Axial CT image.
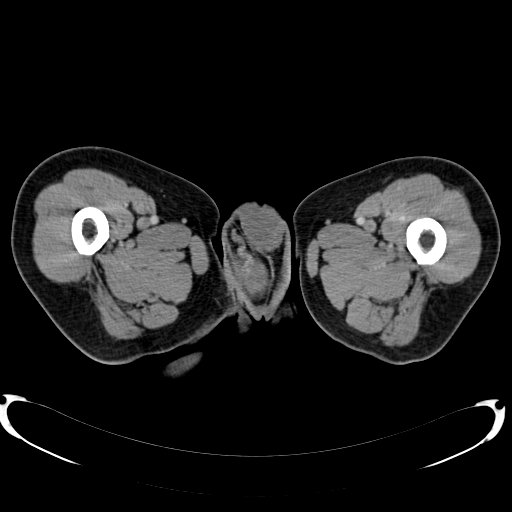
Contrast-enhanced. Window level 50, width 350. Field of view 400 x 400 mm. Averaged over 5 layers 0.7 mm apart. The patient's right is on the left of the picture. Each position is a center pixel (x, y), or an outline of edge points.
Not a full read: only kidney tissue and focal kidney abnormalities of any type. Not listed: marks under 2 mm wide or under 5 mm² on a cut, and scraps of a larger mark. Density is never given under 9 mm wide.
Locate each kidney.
This slice is roughly 28 cm below the level of the kidneys and shows no kidney.
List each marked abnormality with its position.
None.